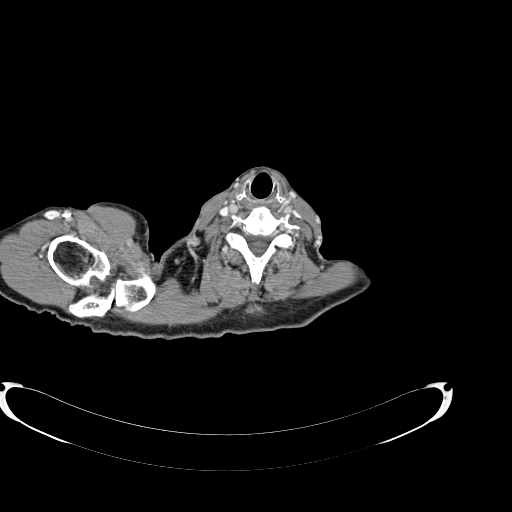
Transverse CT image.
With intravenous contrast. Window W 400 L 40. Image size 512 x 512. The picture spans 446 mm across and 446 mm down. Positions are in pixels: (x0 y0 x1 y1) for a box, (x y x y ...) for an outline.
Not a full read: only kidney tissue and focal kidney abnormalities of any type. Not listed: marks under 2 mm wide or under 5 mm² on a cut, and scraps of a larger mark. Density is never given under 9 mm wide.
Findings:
This slice is roughly 32 cm above the level of the kidneys and shows no kidney.